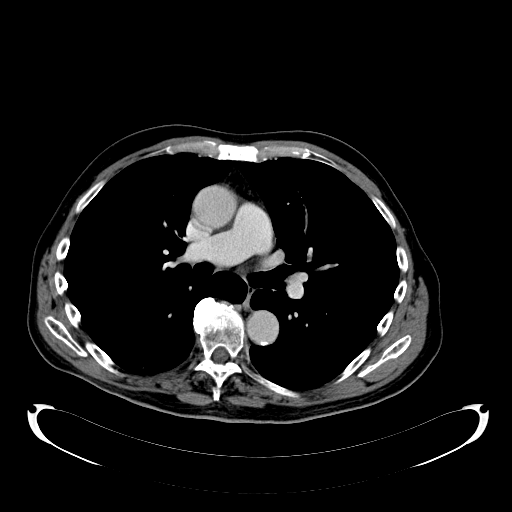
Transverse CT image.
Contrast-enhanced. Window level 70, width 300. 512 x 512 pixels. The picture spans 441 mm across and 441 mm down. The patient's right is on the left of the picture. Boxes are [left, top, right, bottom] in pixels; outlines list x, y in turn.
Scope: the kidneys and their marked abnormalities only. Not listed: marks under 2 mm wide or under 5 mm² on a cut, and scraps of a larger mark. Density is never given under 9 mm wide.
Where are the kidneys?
The slice lies above the level of the kidneys, by roughly 14 cm; no kidney tissue is cut.
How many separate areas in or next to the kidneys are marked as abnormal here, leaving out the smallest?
None.